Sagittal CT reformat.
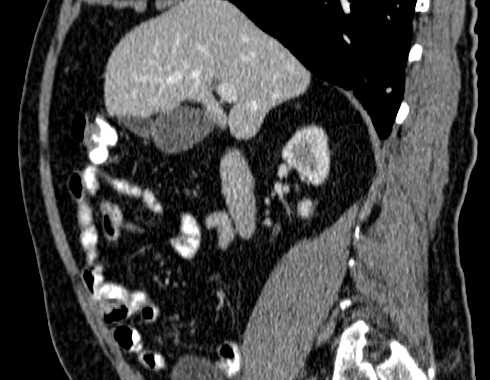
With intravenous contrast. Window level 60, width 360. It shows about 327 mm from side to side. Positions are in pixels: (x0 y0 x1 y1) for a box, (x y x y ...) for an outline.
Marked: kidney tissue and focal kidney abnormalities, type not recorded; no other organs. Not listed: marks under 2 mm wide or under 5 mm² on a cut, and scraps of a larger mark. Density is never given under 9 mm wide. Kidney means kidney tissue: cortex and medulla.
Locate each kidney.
Right kidney tissue: in two parts, outline (308 124 315 124 322 128 323 131 326 133 327 140 329 142 329 175 326 181 320 186 314 186 308 181 307 178 302 177 295 169 290 168 285 163 282 157 282 151 284 147 294 135 294 133 303 126 306 126) and (297 198 313 220).
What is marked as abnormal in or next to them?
No focal lesion is recorded in the right kidney on this cut.